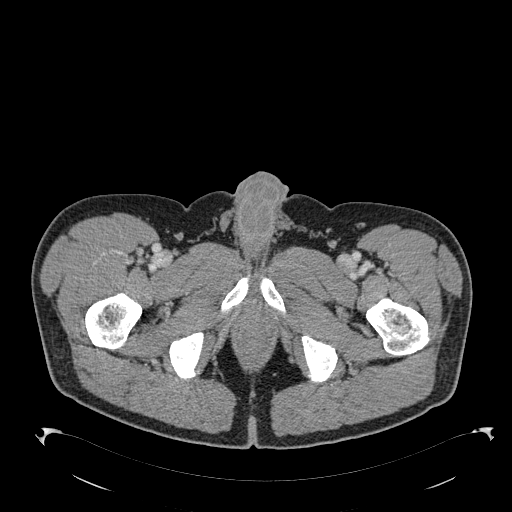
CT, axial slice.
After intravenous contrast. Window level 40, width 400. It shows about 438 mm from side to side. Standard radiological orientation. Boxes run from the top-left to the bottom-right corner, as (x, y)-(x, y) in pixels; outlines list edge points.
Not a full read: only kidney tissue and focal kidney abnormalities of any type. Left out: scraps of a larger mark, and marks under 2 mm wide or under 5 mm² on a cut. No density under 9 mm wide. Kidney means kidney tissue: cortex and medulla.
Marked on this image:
No kidney is on this slice, which lies roughly 21 cm below the level of the kidneys.